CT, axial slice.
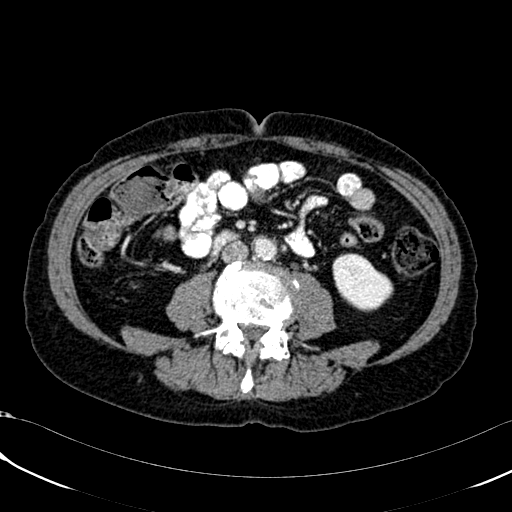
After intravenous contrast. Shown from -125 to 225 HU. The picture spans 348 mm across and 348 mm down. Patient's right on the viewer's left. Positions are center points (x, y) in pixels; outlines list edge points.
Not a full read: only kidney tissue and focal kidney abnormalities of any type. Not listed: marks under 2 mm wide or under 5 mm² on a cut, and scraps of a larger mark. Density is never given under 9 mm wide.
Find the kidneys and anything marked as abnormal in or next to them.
No right kidney on this image. Left kidney tissue: outline (344, 255) (360, 255) (364, 257) (377, 271) (382, 273) (388, 280) (392, 288) (391, 294) (377, 308) (371, 310) (359, 309) (351, 305) (342, 295) (334, 276) (334, 262) (338, 257), at the level of its lower pole.
The left kidney shows no marked focal lesion here.